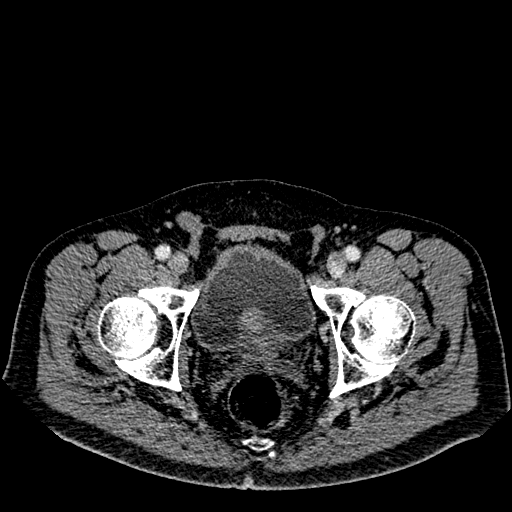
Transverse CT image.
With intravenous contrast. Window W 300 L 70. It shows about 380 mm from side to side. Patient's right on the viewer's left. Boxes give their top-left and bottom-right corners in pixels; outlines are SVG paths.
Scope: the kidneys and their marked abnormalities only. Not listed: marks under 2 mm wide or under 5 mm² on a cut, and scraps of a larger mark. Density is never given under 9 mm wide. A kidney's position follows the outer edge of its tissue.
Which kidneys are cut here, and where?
This slice is about 15 cm below the level of the kidney and shows no kidney.
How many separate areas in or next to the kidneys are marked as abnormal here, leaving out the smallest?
None.